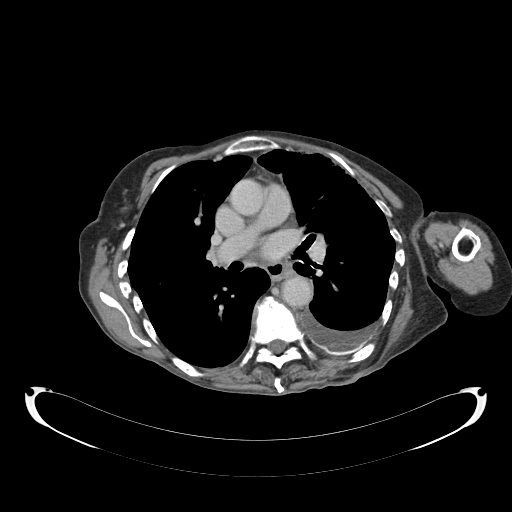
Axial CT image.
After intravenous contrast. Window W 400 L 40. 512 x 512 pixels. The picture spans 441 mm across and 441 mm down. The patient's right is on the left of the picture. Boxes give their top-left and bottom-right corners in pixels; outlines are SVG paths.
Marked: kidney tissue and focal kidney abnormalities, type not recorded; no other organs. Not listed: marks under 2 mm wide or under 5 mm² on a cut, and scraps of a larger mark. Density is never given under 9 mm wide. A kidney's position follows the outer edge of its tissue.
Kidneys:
No kidney is on this slice, which lies about 12 cm above the level of the kidneys.